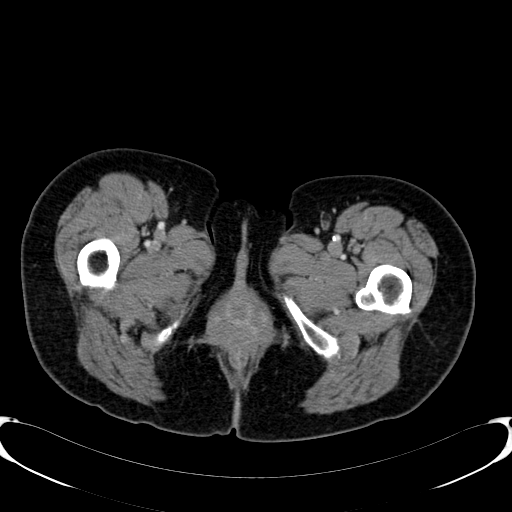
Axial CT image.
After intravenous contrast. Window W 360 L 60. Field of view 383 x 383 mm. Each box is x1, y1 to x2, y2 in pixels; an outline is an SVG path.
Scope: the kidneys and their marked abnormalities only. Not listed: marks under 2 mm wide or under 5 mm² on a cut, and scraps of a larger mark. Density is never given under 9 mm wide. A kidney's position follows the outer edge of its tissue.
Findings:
The slice lies below the level of the kidneys, by about 22 cm; no kidney tissue is cut.